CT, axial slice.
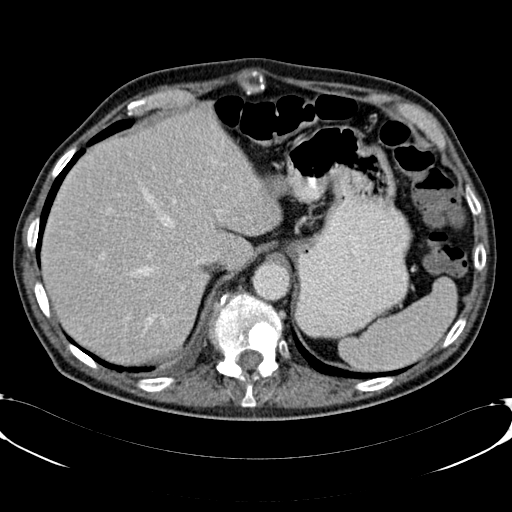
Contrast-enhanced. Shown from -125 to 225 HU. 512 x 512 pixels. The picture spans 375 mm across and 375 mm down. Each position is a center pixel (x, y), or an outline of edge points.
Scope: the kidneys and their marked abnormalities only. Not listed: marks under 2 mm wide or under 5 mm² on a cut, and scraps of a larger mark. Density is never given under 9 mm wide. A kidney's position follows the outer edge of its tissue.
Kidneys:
The slice lies above the level of the kidneys, by about 3 cm; no kidney tissue is cut.